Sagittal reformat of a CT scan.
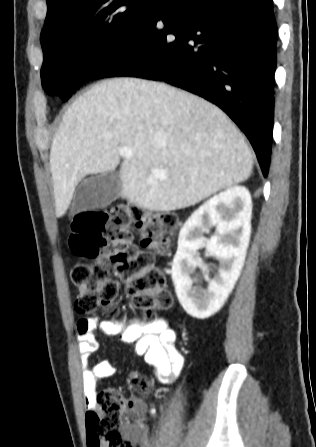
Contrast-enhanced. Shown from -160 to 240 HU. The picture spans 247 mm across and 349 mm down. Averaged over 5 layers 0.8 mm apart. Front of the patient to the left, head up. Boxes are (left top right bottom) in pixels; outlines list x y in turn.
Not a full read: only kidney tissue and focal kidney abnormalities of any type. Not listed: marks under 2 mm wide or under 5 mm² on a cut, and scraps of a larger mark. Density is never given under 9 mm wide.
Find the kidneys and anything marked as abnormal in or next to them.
Right kidney tissue: (170 184 255 321).
The right kidney shows no marked focal abnormality here.